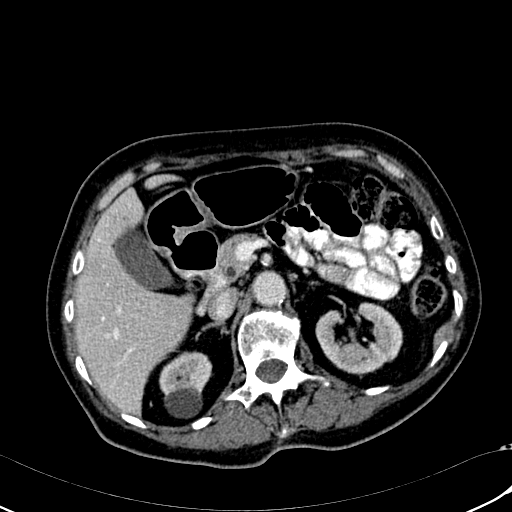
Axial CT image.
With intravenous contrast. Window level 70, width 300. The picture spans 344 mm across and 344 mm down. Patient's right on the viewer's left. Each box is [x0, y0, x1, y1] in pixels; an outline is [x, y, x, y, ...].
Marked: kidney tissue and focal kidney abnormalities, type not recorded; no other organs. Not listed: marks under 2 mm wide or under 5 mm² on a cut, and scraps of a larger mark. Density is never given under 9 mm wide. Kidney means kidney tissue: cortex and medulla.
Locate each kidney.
Right kidney tissue: outline [184, 353, 201, 353, 204, 355, 211, 365, 211, 373, 209, 378, 201, 394, 194, 389, 182, 388, 171, 393, 167, 396, 159, 385, 159, 374, 166, 363], at the level of its upper pole. The left renal parenchyma is at [314, 302, 404, 376].
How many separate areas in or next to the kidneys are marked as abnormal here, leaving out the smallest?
One.
The right kidney has a focal abnormality of 2.6 x 2.1 cm, posterior part, outline [182, 388, 183, 389, 185, 388, 195, 389, 203, 398, 203, 408, 195, 417, 179, 418, 171, 415, 167, 411, 164, 404, 164, 399, 170, 393]; attenuation near 10 HU, near water density.